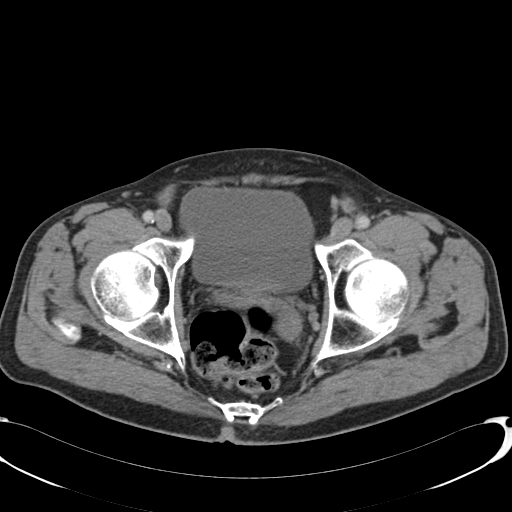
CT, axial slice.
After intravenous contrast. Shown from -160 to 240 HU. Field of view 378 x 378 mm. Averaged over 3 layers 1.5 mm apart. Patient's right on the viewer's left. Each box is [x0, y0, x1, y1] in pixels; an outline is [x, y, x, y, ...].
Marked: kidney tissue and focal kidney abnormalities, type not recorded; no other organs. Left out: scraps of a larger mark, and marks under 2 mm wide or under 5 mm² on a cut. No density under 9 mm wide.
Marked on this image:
The slice lies below the level of the kidneys, by roughly 13 cm; no kidney tissue is cut.